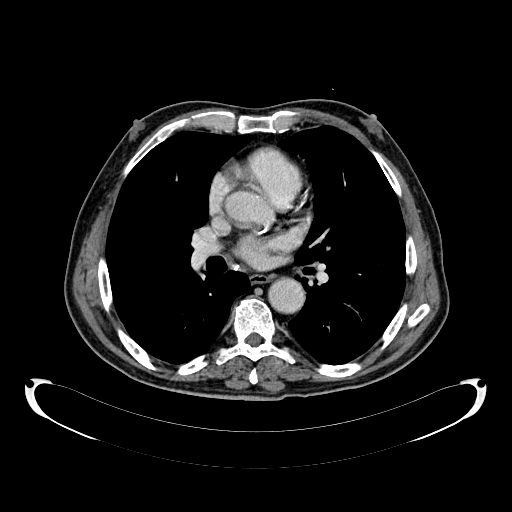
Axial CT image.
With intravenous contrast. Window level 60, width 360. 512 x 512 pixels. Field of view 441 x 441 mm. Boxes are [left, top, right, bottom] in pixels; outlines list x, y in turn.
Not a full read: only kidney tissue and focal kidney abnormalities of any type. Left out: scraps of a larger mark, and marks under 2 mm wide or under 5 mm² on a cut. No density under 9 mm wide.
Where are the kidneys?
No kidney is on this slice, which lies about 12 cm above the level of the kidneys.
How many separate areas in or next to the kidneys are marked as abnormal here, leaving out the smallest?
None.